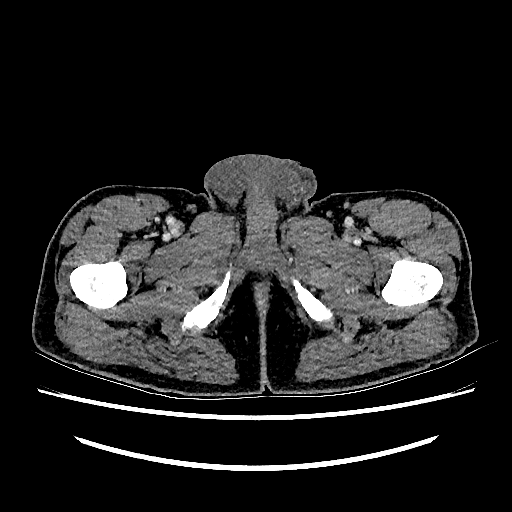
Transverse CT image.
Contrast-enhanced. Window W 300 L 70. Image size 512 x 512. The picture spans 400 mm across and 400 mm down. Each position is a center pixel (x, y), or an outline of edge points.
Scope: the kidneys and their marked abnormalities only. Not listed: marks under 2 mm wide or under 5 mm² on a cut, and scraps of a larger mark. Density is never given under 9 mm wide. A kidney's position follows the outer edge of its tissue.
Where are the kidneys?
This slice is about 23 cm below the level of the kidneys and shows no kidney.
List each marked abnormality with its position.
None.